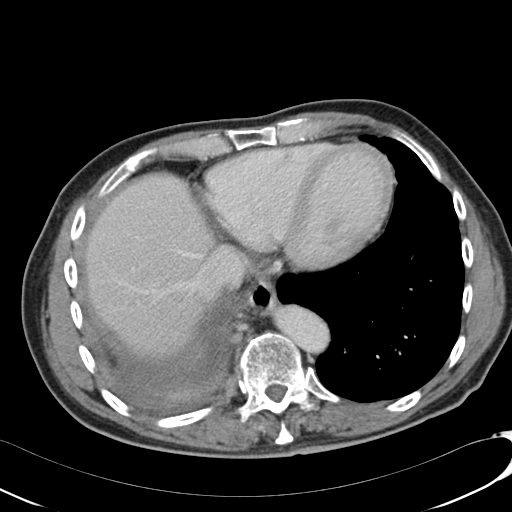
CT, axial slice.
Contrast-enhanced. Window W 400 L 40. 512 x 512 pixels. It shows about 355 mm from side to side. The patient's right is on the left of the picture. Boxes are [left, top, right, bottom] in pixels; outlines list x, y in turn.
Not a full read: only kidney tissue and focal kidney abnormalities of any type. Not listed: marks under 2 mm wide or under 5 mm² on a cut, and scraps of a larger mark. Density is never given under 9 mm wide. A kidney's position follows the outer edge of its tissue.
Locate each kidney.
The slice lies above the level of the kidneys, by roughly 6 cm; no kidney tissue is cut.
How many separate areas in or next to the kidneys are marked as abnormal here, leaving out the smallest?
None.